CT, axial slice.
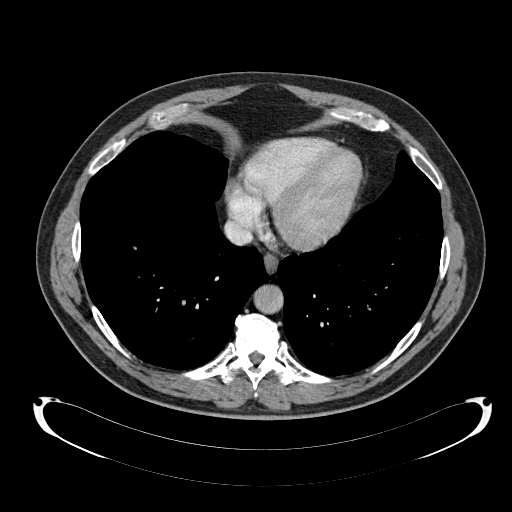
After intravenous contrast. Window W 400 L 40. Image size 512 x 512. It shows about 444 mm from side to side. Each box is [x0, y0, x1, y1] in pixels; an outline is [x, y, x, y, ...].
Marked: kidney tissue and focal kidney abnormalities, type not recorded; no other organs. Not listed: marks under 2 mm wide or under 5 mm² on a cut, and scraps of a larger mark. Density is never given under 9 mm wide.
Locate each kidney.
The slice lies above the level of the kidneys, by about 9 cm; no kidney tissue is cut.
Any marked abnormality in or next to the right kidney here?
No.
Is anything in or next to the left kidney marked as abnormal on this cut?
No.